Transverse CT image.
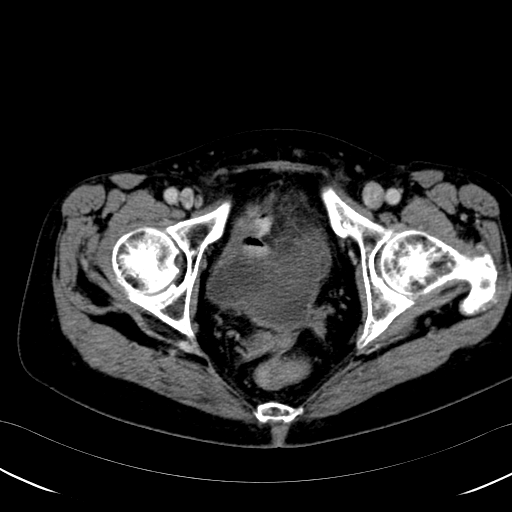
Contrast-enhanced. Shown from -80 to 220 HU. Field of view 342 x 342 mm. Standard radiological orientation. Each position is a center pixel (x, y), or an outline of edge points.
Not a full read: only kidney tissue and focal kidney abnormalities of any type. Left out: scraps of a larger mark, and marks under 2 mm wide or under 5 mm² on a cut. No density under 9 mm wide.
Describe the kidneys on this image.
The slice lies below the level of the kidneys, by about 14 cm; no kidney tissue is cut.